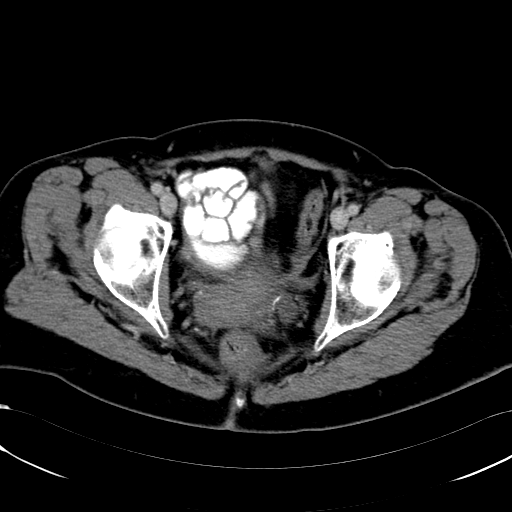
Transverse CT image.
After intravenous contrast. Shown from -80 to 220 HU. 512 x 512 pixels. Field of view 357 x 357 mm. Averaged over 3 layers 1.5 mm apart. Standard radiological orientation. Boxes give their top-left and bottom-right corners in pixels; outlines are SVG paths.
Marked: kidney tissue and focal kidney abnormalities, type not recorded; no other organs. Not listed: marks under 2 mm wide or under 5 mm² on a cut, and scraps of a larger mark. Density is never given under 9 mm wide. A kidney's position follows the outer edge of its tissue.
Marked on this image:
No kidney is on this slice, which lies roughly 12 cm below the level of the kidneys.